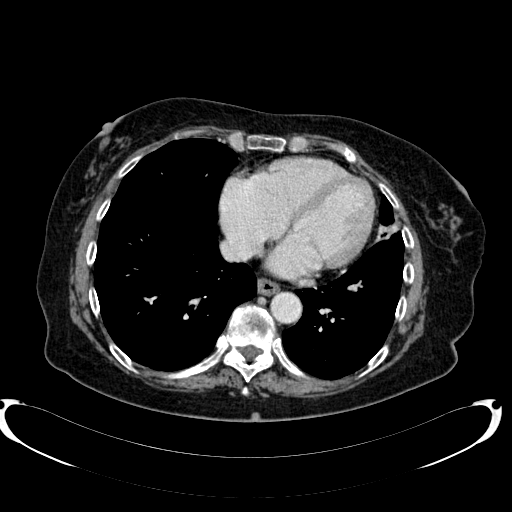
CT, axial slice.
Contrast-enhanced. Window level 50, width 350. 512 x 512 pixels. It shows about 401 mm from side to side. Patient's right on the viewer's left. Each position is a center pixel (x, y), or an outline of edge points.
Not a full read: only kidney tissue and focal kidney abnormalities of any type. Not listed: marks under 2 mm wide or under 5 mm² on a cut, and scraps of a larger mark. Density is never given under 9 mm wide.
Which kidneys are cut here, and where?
The slice lies above the level of the kidneys, by about 7 cm; no kidney tissue is cut.
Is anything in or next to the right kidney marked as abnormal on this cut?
No.
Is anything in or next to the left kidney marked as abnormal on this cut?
No.